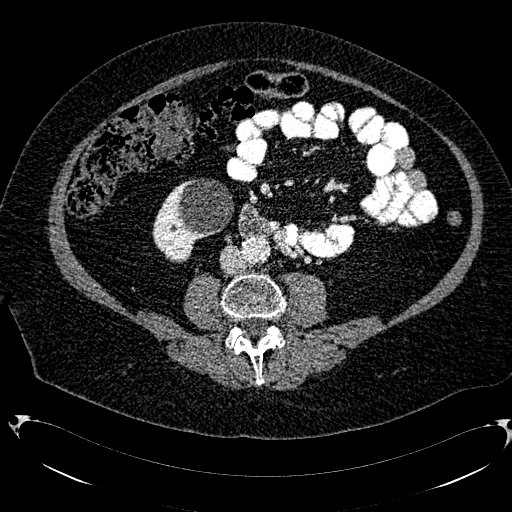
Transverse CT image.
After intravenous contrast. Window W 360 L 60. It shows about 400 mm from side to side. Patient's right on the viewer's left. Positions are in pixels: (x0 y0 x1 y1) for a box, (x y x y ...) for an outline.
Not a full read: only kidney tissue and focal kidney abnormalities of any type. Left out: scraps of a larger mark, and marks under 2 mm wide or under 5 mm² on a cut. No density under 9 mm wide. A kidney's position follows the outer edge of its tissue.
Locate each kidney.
Right kidney tissue: outline (190 180 192 181 183 190 182 194 179 197 180 215 190 230 207 236 196 239 192 243 189 256 183 261 177 261 168 257 158 246 155 239 155 223 162 207 169 196 181 184). The left kidney ends at about this level.
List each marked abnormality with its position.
Focal lesion of the right kidney, anteromedial part, 44 by 43 mm, outline (197 180 210 180 223 184 229 190 233 198 233 213 231 218 220 230 214 233 202 234 189 230 180 216 179 196 188 184); attenuation near 10 HU, darker than the nearby kidney tissue (about 170 HU).